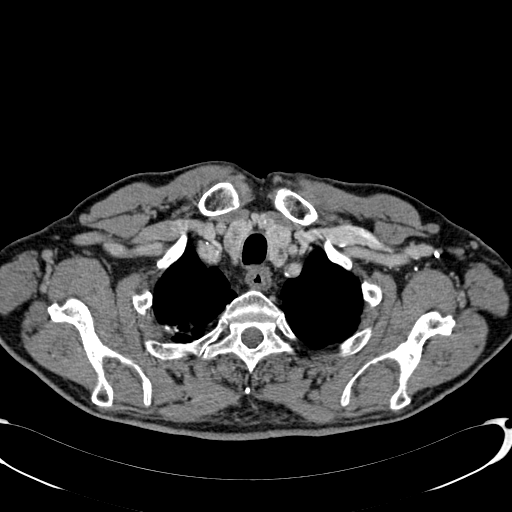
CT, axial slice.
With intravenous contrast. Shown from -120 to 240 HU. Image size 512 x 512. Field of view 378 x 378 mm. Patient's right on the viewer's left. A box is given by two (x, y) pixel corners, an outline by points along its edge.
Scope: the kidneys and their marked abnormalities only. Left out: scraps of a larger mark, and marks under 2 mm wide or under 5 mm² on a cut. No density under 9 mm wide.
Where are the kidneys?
This slice is roughly 29 cm above the level of the kidneys and shows no kidney.
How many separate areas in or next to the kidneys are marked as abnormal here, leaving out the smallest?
None.